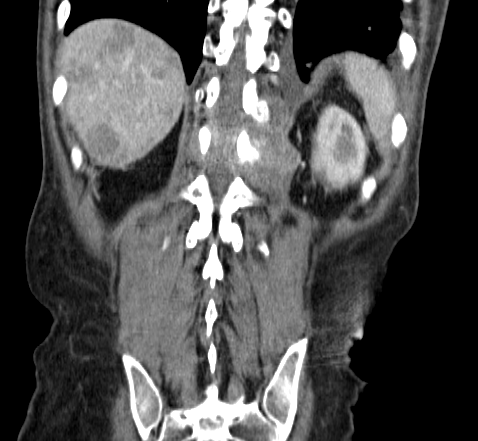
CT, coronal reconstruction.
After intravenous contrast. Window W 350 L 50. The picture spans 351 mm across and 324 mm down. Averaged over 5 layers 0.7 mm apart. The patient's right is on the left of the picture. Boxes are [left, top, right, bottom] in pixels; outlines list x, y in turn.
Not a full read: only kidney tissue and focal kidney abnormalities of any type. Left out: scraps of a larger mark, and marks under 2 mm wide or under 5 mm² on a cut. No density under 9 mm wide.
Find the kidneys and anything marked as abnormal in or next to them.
The right kidney is not seen on this cut. Left kidney tissue: outline [329, 106, 337, 106, 342, 110, 353, 115, 360, 127, 366, 142, 364, 161, 360, 170, 360, 175, 357, 179, 347, 181, 346, 180, 343, 182, 334, 182, 331, 178, 327, 176, 329, 172, 328, 171, 321, 169, 324, 166, 321, 164, 318, 166, 314, 163, 316, 159, 315, 155, 313, 152, 318, 150, 316, 149, 318, 144, 316, 140, 319, 135, 320, 123, 324, 119, 324, 111].
The left kidney shows no marked focal lesion here.